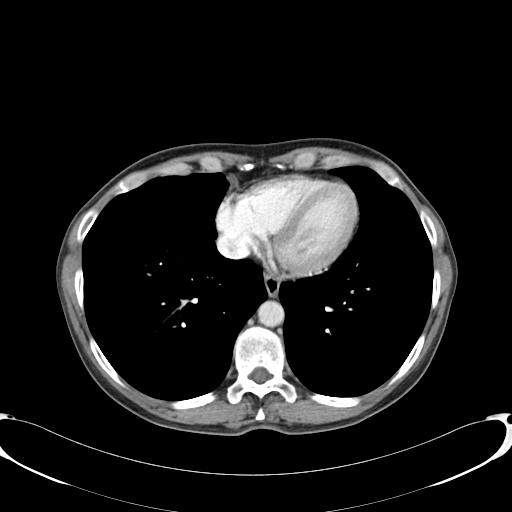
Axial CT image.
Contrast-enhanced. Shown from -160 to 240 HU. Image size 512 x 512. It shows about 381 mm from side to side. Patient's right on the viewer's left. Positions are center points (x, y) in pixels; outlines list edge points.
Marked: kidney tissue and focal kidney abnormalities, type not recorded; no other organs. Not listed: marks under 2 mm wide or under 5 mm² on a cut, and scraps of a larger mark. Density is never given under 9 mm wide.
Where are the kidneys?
No kidney is on this slice, which lies about 7 cm above the level of the kidneys.
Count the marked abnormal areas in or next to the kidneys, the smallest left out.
None.